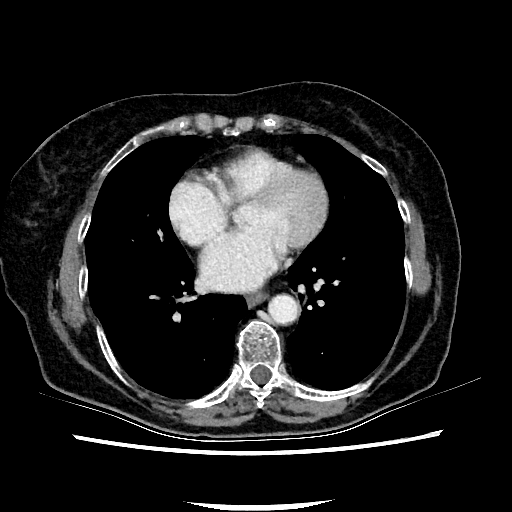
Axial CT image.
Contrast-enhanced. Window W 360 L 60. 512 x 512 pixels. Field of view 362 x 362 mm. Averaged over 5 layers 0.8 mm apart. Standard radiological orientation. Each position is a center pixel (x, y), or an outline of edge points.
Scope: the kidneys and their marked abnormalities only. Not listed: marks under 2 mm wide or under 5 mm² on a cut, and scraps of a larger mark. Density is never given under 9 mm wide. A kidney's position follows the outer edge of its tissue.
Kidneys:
No kidney is on this slice, which lies roughly 10 cm above the level of the kidneys.